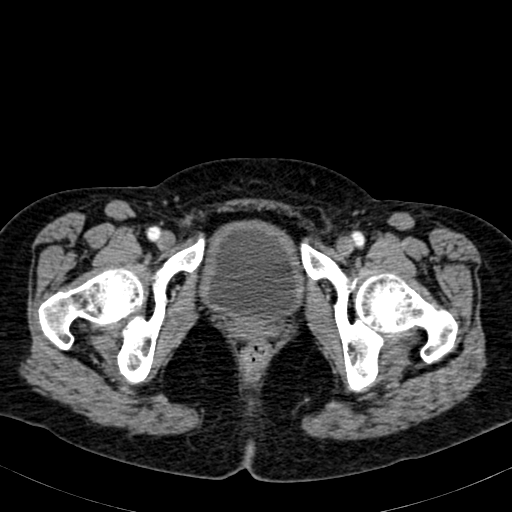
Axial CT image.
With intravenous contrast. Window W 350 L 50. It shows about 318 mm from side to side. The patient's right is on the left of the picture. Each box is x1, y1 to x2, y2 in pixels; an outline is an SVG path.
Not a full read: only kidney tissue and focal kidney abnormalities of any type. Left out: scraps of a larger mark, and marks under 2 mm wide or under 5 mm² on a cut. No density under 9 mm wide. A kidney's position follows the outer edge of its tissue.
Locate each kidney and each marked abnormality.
No kidney is on this slice, which lies roughly 20 cm below the level of the kidneys.